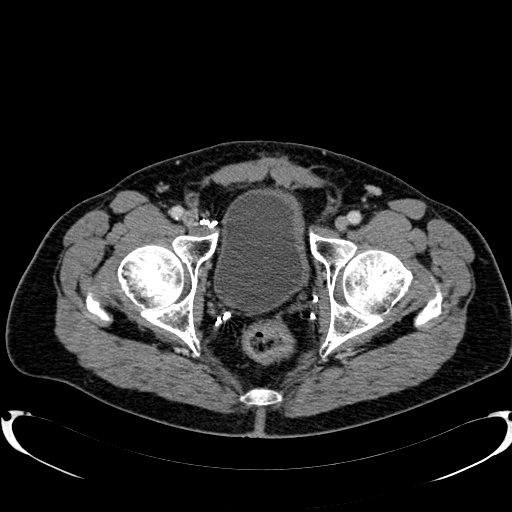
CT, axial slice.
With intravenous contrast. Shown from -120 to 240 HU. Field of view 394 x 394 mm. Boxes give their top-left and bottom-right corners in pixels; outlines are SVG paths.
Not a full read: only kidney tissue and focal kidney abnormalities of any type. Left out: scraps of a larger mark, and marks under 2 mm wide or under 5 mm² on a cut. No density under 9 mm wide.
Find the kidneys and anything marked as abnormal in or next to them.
No kidney is on this slice, which lies about 17 cm below the level of the kidneys.